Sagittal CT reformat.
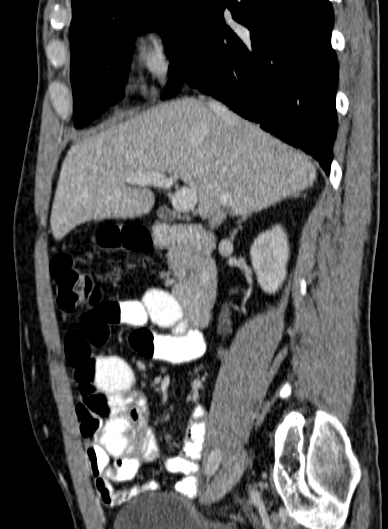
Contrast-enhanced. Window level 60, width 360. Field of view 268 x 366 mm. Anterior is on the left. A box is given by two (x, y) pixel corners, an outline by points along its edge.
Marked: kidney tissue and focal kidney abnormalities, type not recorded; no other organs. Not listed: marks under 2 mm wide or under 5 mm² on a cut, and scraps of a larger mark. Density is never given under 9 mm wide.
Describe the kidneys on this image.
The right renal parenchyma is at (249, 224)-(291, 295).
The right kidney shows no marked focal lesion here.